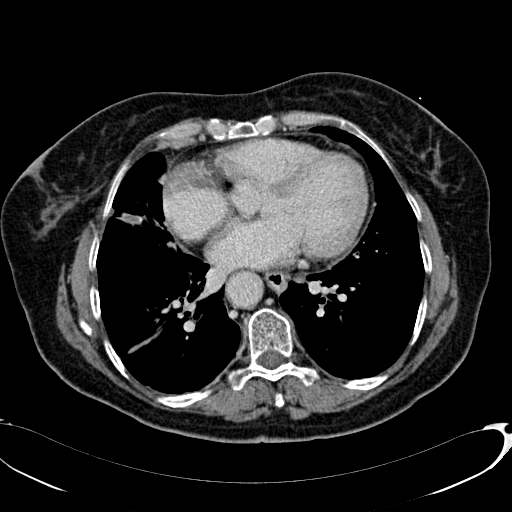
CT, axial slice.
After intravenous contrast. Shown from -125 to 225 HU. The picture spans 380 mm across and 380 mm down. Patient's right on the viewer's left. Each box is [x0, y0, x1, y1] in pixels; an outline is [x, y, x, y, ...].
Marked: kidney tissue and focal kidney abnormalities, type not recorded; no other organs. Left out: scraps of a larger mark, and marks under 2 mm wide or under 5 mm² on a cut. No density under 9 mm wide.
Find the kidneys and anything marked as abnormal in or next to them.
This slice is roughly 10 cm above the level of the kidneys and shows no kidney.